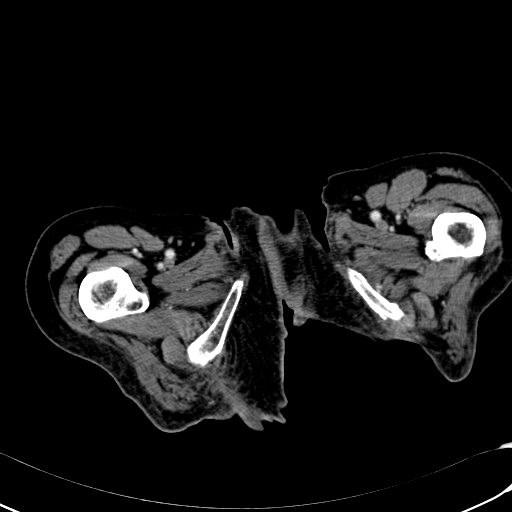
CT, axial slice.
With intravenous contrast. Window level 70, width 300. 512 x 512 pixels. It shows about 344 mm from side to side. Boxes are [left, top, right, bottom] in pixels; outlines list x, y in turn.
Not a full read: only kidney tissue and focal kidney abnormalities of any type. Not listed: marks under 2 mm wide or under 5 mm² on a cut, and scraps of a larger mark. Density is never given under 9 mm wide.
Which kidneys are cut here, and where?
No kidney is on this slice, which lies about 23 cm below the level of the kidneys.
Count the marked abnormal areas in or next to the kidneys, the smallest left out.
None.